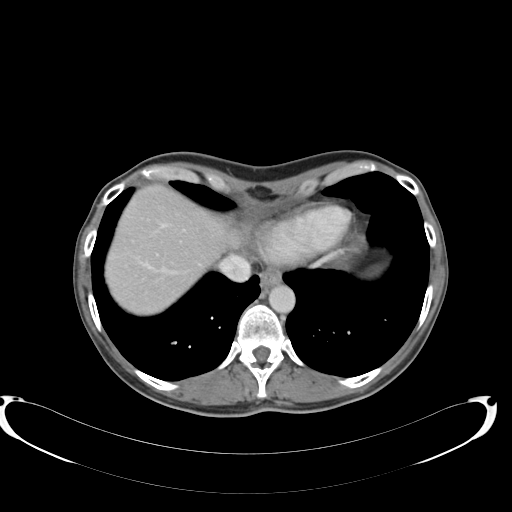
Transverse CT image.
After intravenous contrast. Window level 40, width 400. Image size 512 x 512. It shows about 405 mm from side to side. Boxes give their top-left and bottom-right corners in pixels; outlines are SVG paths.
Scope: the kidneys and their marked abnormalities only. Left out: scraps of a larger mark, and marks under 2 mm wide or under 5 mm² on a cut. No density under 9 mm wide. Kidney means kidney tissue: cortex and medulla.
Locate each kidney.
The slice lies above the level of the kidney, by about 4 cm; no kidney tissue is cut.
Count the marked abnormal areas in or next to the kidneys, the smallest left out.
None.